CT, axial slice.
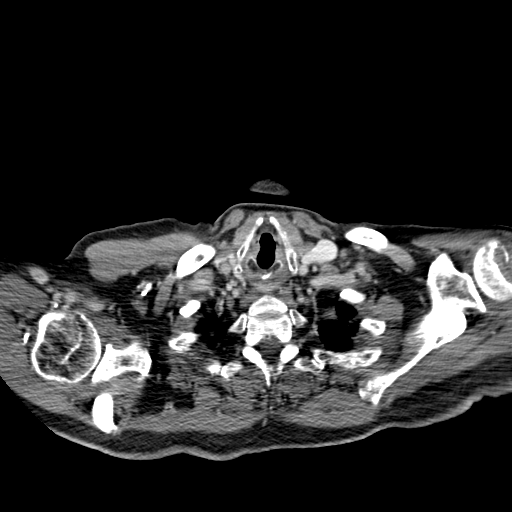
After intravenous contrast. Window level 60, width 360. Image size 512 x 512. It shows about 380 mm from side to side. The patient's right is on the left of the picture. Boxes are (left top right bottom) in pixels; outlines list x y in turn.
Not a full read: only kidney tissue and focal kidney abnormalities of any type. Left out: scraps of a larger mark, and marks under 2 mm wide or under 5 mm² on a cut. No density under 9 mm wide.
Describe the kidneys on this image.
The slice lies above the level of the kidney, by about 27 cm; no kidney tissue is cut.